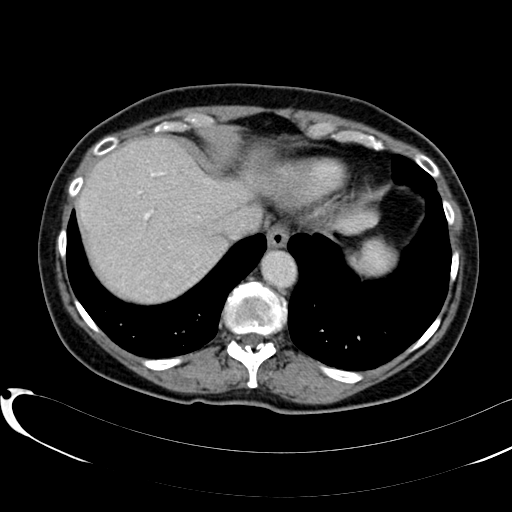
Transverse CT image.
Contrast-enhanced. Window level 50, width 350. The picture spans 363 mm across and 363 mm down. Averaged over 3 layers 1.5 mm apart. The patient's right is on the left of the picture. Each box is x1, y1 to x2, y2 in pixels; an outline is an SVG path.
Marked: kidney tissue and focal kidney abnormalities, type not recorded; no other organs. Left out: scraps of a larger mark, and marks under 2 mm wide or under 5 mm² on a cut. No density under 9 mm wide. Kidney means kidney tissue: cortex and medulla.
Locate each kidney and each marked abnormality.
No kidney is on this slice, which lies roughly 4 cm above the level of the kidneys.